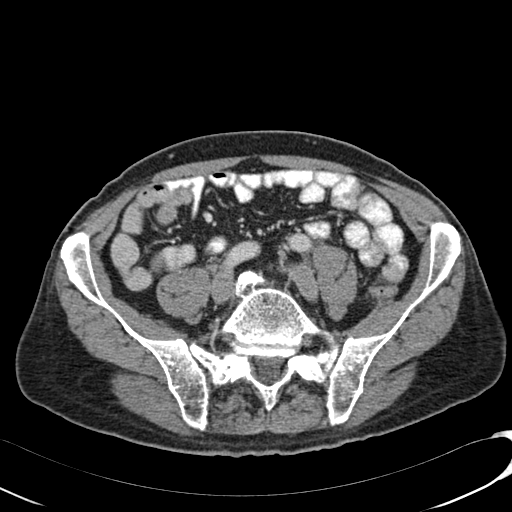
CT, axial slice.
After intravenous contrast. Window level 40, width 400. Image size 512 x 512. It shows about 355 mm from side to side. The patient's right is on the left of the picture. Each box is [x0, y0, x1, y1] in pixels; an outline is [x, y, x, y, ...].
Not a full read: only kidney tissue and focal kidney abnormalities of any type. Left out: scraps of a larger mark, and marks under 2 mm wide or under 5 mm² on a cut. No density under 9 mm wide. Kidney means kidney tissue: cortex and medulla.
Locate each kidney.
The slice lies below the level of the kidneys, by about 6 cm; no kidney tissue is cut.
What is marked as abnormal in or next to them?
None.